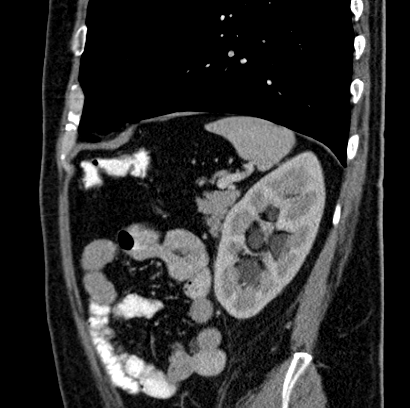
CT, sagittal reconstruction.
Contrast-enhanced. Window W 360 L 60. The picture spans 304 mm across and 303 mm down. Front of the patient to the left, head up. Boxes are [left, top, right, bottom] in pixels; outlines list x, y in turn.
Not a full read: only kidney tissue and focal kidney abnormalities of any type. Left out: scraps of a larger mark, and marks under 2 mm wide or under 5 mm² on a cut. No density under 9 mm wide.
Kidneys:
Left kidney tissue: outline [304, 152, 311, 152, 317, 158, 323, 171, 324, 185, 326, 191, 326, 200, 322, 219, 320, 221, 319, 229, 317, 231, 311, 249, 291, 282, 257, 315, 249, 319, 236, 319, 226, 311, 226, 309, 219, 303, 215, 296, 215, 260, 218, 254, 219, 243, 222, 236, 223, 223, 230, 210, 246, 194, 251, 187, 285, 162].
The left kidney shows no marked focal abnormality here.